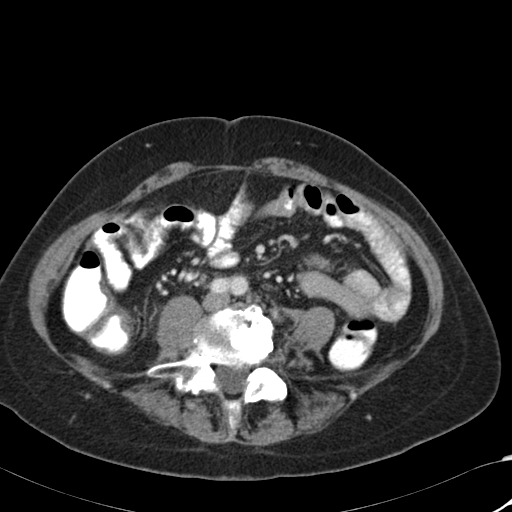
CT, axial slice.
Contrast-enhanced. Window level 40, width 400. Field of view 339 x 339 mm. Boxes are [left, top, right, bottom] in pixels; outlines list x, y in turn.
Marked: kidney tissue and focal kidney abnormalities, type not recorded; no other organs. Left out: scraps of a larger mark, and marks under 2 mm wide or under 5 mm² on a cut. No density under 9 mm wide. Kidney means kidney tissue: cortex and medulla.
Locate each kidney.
No kidney is on this slice, which lies roughly 3 cm below the level of the kidney.
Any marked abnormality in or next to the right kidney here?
No.
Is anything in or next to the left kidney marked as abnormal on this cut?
No.